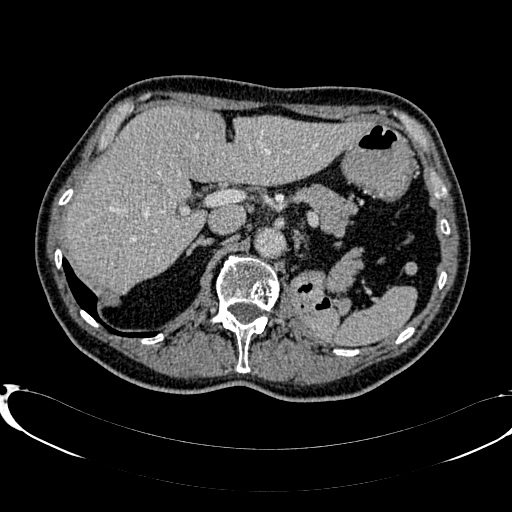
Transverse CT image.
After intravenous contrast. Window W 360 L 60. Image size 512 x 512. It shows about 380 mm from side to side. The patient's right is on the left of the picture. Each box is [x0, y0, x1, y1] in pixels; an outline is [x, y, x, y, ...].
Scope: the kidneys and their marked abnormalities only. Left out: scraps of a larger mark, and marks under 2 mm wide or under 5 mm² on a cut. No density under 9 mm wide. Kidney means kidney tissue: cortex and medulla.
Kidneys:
No kidney is on this slice, which lies less than 3 cm above the level of the kidney.